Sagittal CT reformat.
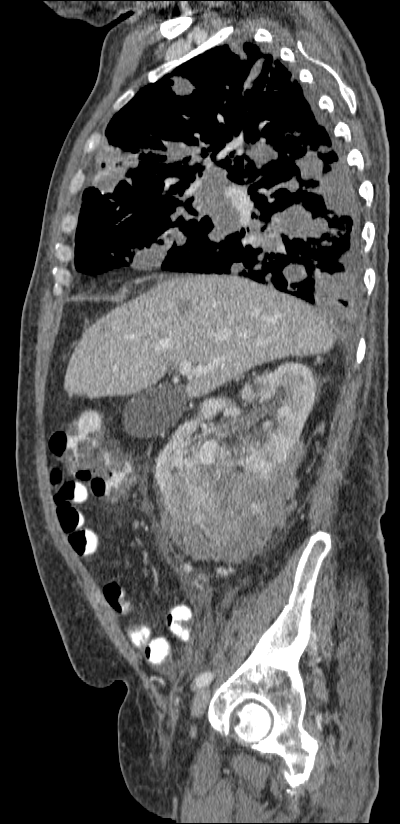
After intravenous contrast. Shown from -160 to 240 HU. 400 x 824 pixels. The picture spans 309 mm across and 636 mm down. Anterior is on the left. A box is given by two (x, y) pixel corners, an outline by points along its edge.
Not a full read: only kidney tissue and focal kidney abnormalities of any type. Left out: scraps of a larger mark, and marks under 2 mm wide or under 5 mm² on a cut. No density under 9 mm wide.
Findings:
Right kidney tissue: in three parts, outline (191, 420) (196, 420) (197, 424) (195, 427) (195, 431) (189, 438) (208, 439) (208, 441) (203, 445) (193, 445) (184, 451) (181, 451) (179, 455) (175, 455) (174, 461) (178, 463) (180, 467) (171, 469) (169, 471) (165, 471) (159, 478) (156, 478) (156, 463) (159, 453) (171, 440) (176, 430) (184, 422) (189, 422), outline (205, 401) (226, 401) (230, 403) (226, 408) (223, 407) (219, 410) (217, 410) (213, 414) (212, 418) (202, 418) (201, 417) (201, 406) (202, 403) and outline (285, 362) (301, 362) (310, 369) (316, 381) (317, 395) (315, 398) (314, 406) (311, 409) (310, 414) (304, 425) (301, 437) (296, 445) (297, 447) (293, 450) (290, 455) (282, 459) (276, 467) (268, 467) (273, 462) (270, 461) (267, 457) (265, 457) (258, 461) (252, 461) (248, 459) (246, 455) (252, 450) (250, 449) (231, 449) (229, 445) (231, 443) (236, 443) (240, 439) (245, 441) (265, 441) (267, 437) (275, 430) (278, 418) (288, 401) (287, 395) (289, 392) (283, 387) (278, 387) (275, 393) (272, 393) (267, 397) (263, 397) (258, 401) (247, 401) (242, 398) (241, 394) (242, 389) (246, 384) (250, 385) (250, 388) (254, 393) (259, 393) (262, 390) (260, 388) (260, 385) (256, 385) (257, 376) (261, 375) (266, 371) (274, 371) (277, 367).
[{"finding": "focal lesion", "kidney": "right", "size": "134 x 101 mm", "density": "attenuation near 60 HU, hypodense to the adjacent parenchyma (90 HU)", "location": "outline (207, 441) (217, 441) (220, 444) (220, 447) (230, 447) (232, 449) (252, 449) (246, 455) (253, 461) (257, 461) (263, 457) (269, 457) (273, 462) (269, 465) (257, 465) (257, 466) (275, 467) (281, 459) (288, 455) (295, 447) (302, 445) (304, 448) (304, 457) (296, 470) (295, 474) (297, 483) (294, 485) (295, 490) (292, 492) (293, 492) (291, 495) (292, 497) (290, 500) (297, 506) (297, 509) (295, 509) (293, 513) (289, 513) (281, 518) (282, 519) (287, 519) (287, 524) (281, 529) (272, 532) (269, 537) (272, 540) (265, 542) (268, 543) (264, 547) (267, 550) (264, 550) (262, 554) (252, 556) (248, 560) (239, 560) (237, 562) (229, 562) (227, 560) (200, 560) (198, 558) (192, 558) (184, 554) (182, 551) (183, 548) (179, 544) (158, 544) (160, 541) (159, 535) (161, 535) (165, 532) (160, 531) (157, 528) (162, 520) (158, 514) (161, 512) (163, 509) (159, 507) (162, 504) (162, 497) (160, 495) (161, 492) (157, 486) (158, 482) (156, 479) (164, 471) (183, 465) (174, 463) (174, 459) (187, 458) (186, 457) (174, 455) (178, 455) (180, 451) (183, 451) (192, 445) (202, 445)"},
{"finding": "focal lesion", "kidney": "right", "size": "13 x 8 mm", "location": "(247, 378)-(263, 394)"}]